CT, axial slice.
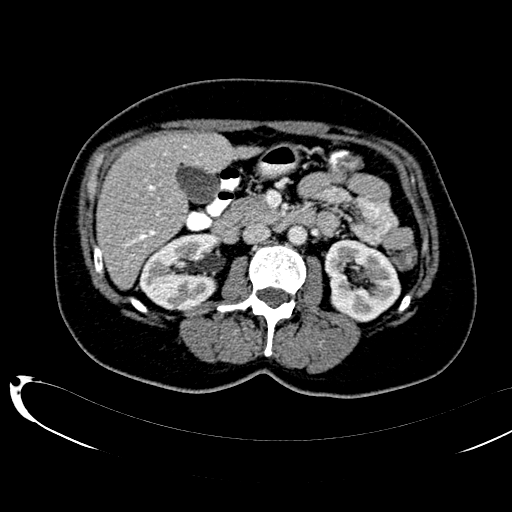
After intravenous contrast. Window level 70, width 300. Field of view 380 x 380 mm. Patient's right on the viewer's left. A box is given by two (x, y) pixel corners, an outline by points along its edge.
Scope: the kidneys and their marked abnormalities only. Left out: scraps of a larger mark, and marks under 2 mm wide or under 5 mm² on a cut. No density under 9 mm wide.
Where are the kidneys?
Right kidney tissue: (138, 233)-(220, 312), at the level of its middle third. The left renal parenchyma is at (324, 238)-(402, 323).
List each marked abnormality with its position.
No abnormality is recorded in either kidney on this cut.